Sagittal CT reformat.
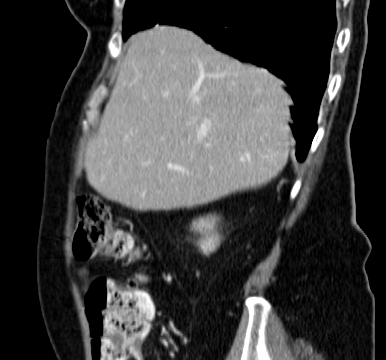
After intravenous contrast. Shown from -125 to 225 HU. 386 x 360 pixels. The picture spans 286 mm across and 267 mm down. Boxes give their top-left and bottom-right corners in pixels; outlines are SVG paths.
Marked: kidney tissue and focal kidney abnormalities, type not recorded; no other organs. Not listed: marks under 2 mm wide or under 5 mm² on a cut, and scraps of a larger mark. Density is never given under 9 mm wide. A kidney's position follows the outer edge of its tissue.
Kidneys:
Right kidney tissue: in two parts, outline M210 216H213L215 219L216 224L215 227H213L208 231H205L203 233H198L194 230L193 224L196 220L201 218H208Z and outline M205 236H217L218 237V247L213 252H204L201 249V240Z.
No focal lesion is recorded in the right kidney on this cut.